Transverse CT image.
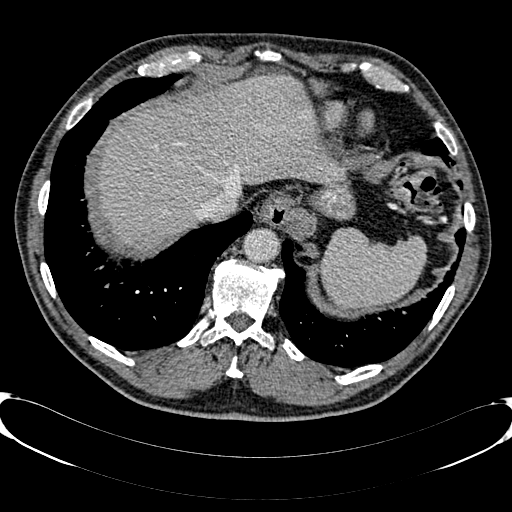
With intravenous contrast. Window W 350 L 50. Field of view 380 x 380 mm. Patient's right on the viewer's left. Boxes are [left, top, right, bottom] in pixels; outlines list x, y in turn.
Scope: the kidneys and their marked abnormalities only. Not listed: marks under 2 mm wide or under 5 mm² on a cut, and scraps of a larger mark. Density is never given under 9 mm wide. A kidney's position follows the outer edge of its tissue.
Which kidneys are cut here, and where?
No kidney is on this slice, which lies about 4 cm above the level of the kidneys.
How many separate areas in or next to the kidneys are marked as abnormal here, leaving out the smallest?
None.